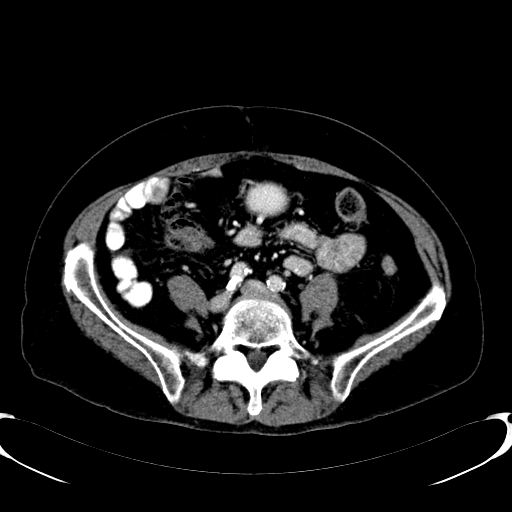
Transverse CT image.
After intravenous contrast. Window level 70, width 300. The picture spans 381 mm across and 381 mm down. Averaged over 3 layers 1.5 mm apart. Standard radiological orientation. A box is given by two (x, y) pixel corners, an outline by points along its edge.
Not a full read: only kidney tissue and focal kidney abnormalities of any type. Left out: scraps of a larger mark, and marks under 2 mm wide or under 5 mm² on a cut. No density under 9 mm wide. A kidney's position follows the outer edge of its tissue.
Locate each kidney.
This slice is less than 3 cm below the level of the kidney and shows no kidney.
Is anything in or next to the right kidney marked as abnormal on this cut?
No.
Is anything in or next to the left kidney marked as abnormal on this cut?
No.